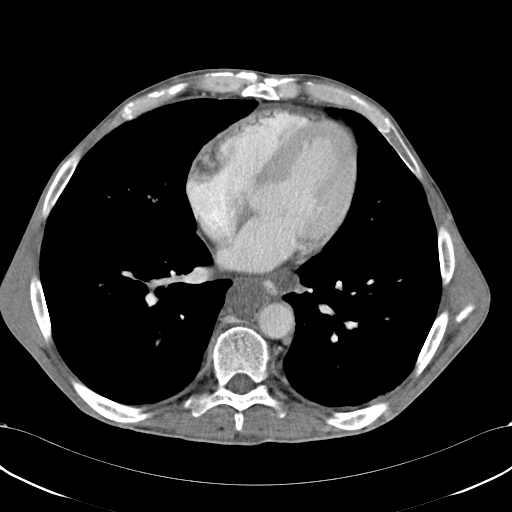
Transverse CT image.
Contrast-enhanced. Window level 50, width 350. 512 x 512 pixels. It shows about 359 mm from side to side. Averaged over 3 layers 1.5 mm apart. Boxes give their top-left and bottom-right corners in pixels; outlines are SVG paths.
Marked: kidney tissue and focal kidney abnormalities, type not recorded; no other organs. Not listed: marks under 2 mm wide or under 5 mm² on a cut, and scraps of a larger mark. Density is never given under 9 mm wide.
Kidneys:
The slice lies above the level of the kidney, by about 14 cm; no kidney tissue is cut.